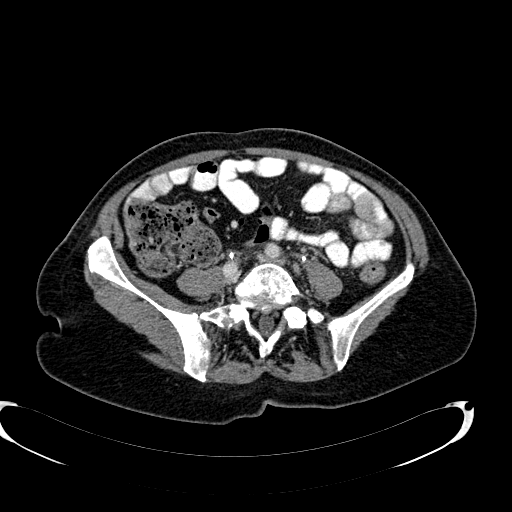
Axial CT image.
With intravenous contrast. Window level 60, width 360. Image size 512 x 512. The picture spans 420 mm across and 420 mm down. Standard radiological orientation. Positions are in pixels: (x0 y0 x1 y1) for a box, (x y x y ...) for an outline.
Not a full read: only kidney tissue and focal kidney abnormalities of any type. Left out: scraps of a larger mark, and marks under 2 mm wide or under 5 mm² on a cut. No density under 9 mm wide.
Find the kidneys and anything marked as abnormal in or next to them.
This slice is about 6 cm below the level of the kidneys and shows no kidney.